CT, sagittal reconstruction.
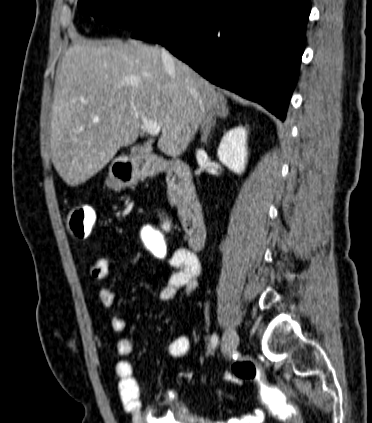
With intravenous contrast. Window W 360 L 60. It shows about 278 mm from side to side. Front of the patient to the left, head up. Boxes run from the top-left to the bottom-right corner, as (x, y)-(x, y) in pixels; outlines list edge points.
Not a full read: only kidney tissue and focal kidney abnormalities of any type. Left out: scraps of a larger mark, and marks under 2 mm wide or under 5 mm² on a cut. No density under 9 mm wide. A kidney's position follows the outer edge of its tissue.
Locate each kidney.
Right kidney tissue: outline (236, 126) (246, 127) (245, 131) (247, 133) (248, 140) (249, 160) (246, 166) (243, 168) (242, 172) (234, 172) (230, 170) (225, 164) (219, 160) (216, 154) (223, 136) (231, 128) (234, 128).
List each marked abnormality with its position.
The right kidney shows no marked lesion here.